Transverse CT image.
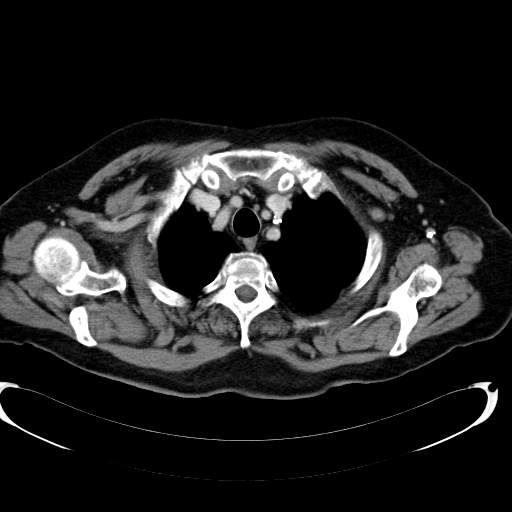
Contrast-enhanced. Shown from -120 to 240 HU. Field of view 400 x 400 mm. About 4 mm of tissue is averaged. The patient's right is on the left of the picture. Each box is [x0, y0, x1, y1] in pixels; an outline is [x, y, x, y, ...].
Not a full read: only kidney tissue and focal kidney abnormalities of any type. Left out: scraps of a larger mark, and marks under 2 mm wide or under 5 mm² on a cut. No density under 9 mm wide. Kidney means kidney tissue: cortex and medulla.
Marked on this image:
The slice lies above the level of the kidneys, by roughly 27 cm; no kidney tissue is cut.